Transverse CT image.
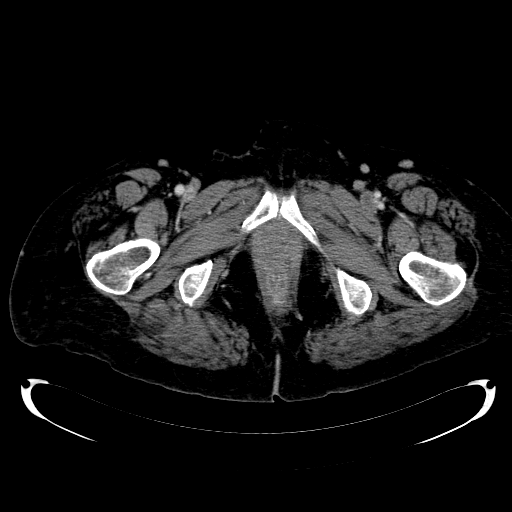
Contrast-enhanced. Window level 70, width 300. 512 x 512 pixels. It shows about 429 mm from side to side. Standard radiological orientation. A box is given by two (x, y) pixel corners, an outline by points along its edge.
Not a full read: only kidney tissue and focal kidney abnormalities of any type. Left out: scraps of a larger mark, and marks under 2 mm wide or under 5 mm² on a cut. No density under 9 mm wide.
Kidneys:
This slice is roughly 21 cm below the level of the kidney and shows no kidney.